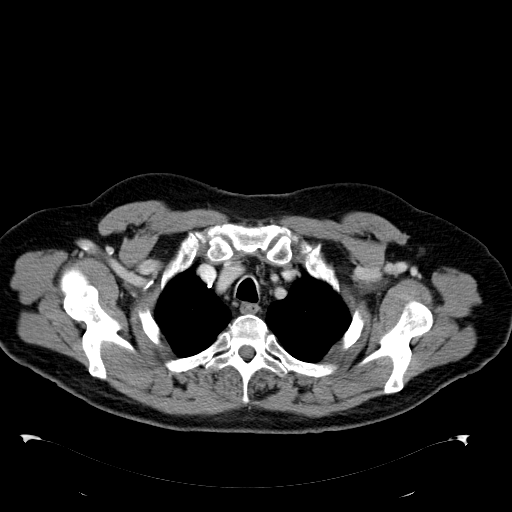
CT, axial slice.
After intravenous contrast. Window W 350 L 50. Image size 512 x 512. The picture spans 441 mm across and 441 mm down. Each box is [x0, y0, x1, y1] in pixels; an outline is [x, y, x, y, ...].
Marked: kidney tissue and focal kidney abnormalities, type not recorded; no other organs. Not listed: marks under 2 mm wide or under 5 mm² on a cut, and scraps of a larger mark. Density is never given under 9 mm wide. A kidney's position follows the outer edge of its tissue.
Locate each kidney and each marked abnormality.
The slice lies above the level of the kidneys, by about 21 cm; no kidney tissue is cut.